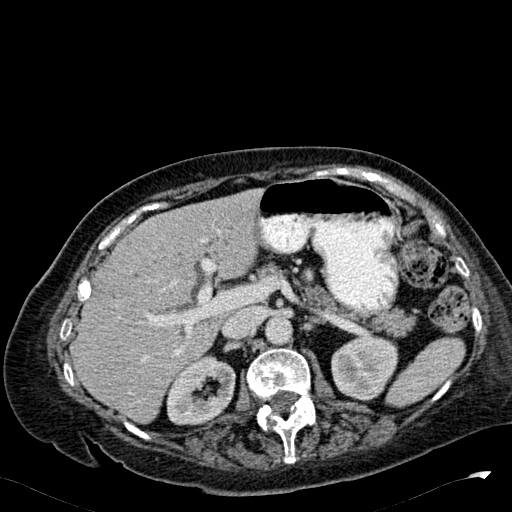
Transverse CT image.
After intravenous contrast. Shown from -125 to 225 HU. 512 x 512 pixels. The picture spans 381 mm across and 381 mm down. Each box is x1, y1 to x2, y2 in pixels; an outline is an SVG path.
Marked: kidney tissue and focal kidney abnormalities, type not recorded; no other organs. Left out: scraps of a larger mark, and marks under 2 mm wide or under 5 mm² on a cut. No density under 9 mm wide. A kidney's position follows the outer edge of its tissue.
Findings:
Right kidney x1=164 y1=353 x2=238 y2=428. Left kidney tissue: x1=329 y1=336 x2=399 y2=402, cut through its upper pole.
No abnormality is recorded in either kidney on this cut.